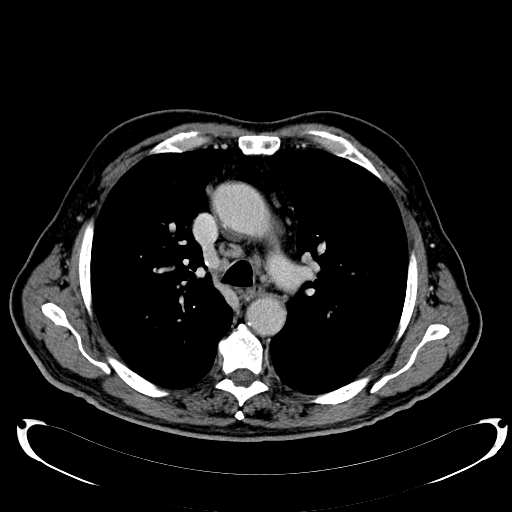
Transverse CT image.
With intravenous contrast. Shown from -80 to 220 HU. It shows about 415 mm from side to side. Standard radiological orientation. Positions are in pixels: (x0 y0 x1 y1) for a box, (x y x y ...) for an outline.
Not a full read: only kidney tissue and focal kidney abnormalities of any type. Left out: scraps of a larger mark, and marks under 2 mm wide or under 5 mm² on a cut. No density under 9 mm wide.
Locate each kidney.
No kidney is on this slice, which lies about 21 cm above the level of the kidneys.
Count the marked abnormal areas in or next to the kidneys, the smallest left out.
None.